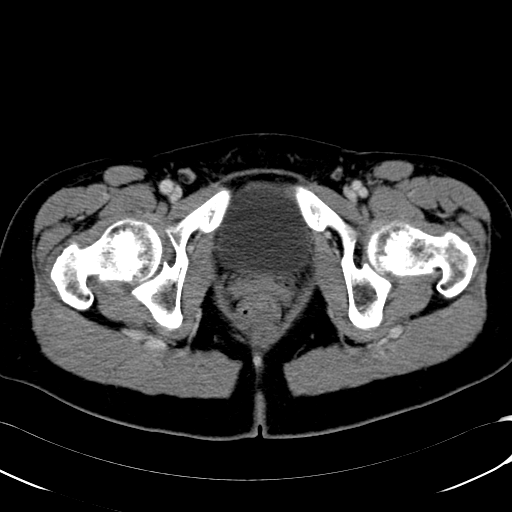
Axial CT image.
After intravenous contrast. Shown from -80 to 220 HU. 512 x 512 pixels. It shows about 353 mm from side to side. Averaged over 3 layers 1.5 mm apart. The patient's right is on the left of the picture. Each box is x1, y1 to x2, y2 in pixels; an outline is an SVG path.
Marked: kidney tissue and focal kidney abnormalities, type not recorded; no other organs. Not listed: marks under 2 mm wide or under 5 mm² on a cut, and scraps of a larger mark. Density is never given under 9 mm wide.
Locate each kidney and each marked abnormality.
No kidney is on this slice, which lies roughly 18 cm below the level of the kidneys.